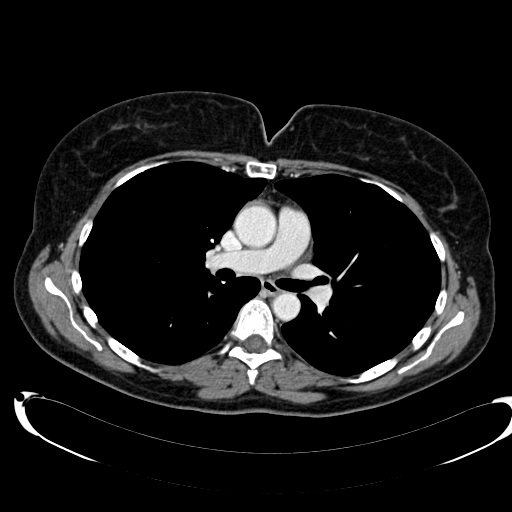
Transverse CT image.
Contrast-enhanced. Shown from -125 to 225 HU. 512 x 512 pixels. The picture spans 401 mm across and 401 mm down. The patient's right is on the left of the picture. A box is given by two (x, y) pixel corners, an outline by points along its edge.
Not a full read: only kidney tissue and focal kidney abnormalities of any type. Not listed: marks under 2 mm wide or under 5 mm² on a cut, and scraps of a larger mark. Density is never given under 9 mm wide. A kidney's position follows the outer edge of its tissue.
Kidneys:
This slice is roughly 16 cm above the level of the kidneys and shows no kidney.